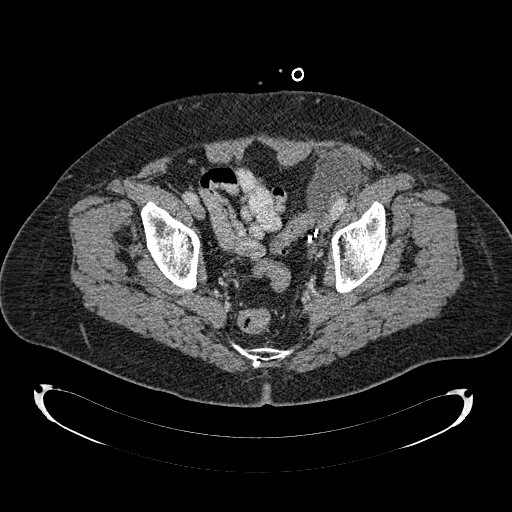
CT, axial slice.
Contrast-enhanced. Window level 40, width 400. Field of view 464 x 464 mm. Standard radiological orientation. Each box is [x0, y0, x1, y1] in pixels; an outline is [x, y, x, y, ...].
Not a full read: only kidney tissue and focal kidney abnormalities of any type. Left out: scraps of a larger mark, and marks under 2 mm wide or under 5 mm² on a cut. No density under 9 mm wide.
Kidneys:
This slice is about 15 cm below the level of the kidneys and shows no kidney.